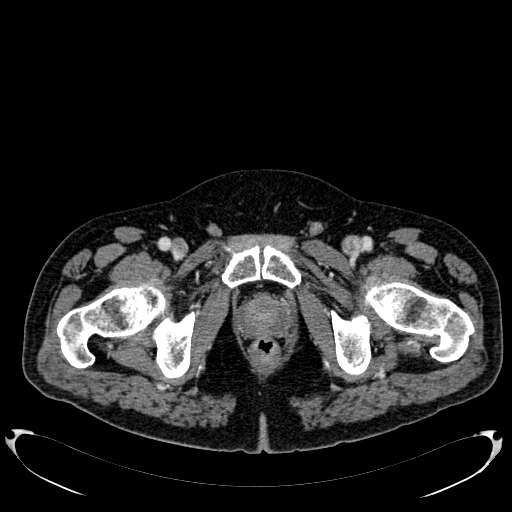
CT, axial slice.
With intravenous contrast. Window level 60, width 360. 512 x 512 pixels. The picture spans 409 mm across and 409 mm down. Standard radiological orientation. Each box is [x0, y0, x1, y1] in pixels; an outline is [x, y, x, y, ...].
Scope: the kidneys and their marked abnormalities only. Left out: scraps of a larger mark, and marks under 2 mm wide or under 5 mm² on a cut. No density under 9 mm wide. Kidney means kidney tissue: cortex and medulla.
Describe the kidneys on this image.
No kidney is on this slice, which lies roughly 21 cm below the level of the kidneys.